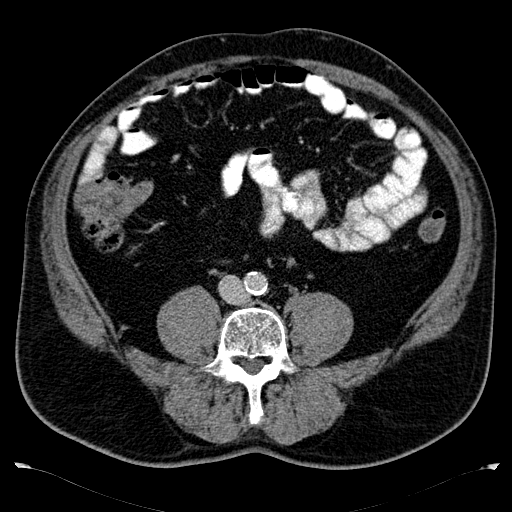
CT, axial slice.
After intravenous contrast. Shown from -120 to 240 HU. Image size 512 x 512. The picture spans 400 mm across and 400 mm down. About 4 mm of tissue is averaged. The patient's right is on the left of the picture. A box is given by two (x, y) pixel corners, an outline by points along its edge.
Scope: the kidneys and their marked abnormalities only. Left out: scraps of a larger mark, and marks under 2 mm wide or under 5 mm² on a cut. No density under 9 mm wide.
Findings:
The slice lies below the level of the kidneys, by less than 3 cm; no kidney tissue is cut.